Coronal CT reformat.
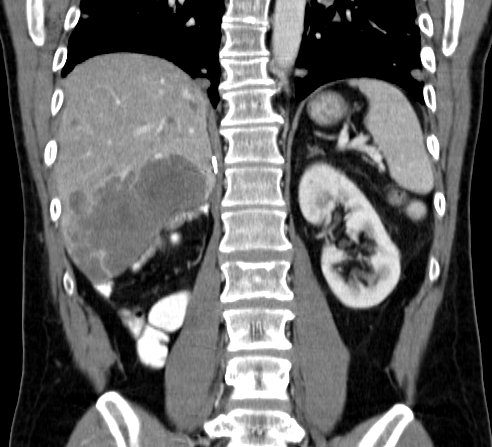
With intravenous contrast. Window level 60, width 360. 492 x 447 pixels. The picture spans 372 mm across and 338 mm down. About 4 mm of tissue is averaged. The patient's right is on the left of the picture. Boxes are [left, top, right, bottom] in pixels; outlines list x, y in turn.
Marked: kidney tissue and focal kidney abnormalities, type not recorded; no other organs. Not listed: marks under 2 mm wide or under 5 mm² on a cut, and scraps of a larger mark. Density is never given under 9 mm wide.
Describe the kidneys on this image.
There is no right kidney. Left kidney [297, 162, 402, 312].
- Left renal focal lesion, at [322, 218, 328, 223]; only its edge is cut here.